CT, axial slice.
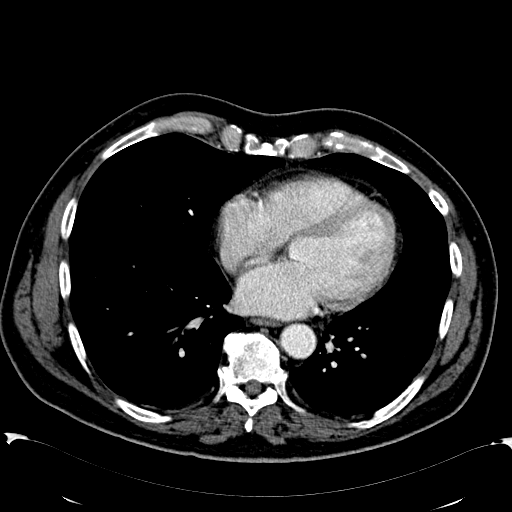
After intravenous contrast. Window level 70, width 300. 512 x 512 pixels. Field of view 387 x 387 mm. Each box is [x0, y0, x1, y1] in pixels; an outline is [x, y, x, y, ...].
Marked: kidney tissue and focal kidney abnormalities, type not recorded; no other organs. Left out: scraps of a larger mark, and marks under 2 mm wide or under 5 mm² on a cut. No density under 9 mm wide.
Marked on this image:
No kidney is on this slice, which lies about 8 cm above the level of the kidneys.